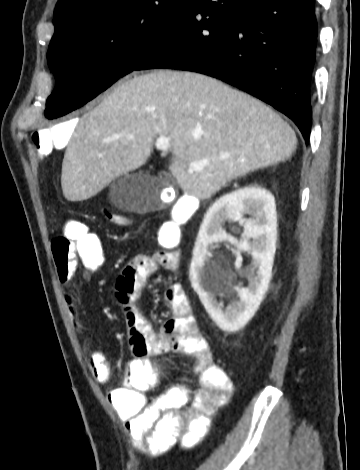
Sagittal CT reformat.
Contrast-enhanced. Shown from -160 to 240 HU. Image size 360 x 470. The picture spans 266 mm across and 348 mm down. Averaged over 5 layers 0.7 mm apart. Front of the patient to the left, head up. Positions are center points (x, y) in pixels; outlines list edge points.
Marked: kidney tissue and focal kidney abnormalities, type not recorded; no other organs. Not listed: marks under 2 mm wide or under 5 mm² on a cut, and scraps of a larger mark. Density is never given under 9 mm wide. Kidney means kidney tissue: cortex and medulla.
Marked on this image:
Right kidney tissue: outline (251, 185) (259, 186) (269, 191) (272, 194) (276, 203) (278, 238) (276, 252) (273, 258) (273, 274) (270, 279) (268, 292) (265, 295) (265, 298) (262, 301) (257, 312) (241, 331) (236, 333) (228, 333) (221, 331) (211, 320) (204, 309) (199, 297) (192, 288) (189, 279) (189, 268) (191, 265) (197, 234) (199, 232) (200, 225) (203, 221) (205, 213) (220, 197) (229, 192).